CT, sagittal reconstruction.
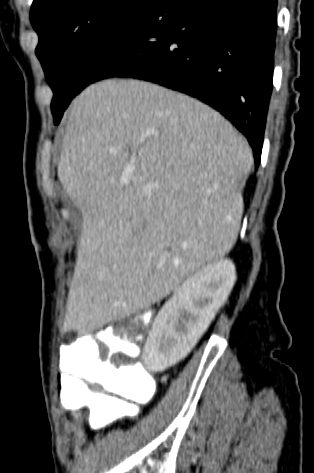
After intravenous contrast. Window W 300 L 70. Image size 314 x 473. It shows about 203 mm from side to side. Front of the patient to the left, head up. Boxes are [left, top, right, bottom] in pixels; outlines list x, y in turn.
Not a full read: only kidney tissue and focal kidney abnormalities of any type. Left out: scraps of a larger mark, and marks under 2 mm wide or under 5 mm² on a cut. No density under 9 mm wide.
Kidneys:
Right kidney tissue: [141, 258, 238, 373].
No focal abnormality is marked in the right kidney on this image.